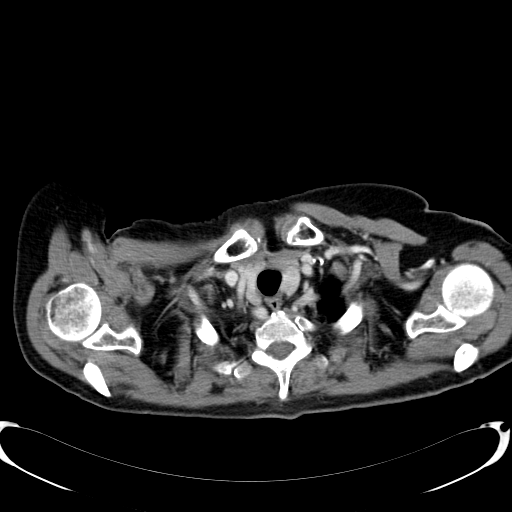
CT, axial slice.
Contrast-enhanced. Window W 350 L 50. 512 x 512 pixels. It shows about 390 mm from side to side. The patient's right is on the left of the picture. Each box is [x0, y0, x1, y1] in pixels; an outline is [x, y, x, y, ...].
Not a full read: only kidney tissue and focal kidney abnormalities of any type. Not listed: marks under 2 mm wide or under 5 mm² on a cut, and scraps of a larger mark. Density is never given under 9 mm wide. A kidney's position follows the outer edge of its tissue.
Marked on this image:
No kidney is on this slice, which lies roughly 26 cm above the level of the kidney.